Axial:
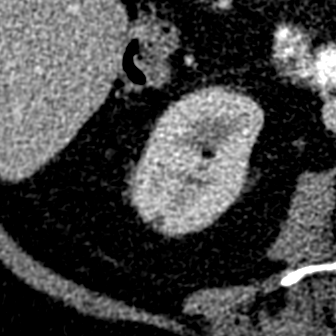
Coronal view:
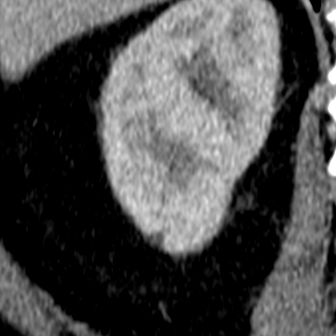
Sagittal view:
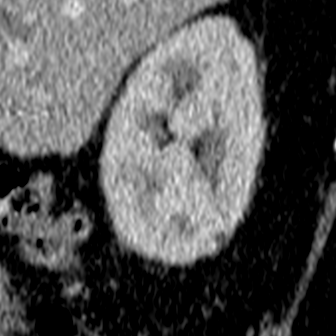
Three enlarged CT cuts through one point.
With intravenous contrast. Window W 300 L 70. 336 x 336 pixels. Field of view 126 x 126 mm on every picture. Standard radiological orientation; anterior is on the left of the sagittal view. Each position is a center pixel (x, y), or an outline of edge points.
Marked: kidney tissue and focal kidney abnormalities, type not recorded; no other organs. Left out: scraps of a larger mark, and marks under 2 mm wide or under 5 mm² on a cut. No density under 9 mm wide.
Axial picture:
Right kidney tissue: outline (204, 89) (224, 89) (228, 91) (236, 91) (237, 94) (252, 99) (253, 102) (258, 103) (264, 115) (264, 125) (260, 133) (260, 139) (254, 144) (252, 155) (248, 157) (248, 179) (244, 185) (244, 189) (238, 193) (236, 201) (233, 202) (228, 209) (214, 221) (212, 225) (200, 229) (193, 229) (190, 233) (173, 235) (162, 229) (165, 223) (162, 217) (158, 216) (156, 221) (151, 221) (145, 219) (143, 217) (143, 213) (137, 209) (137, 205) (135, 203) (135, 192) (131, 189) (131, 176) (135, 174) (135, 168) (139, 164) (139, 160) (141, 160) (145, 154) (147, 142) (151, 140) (153, 128) (159, 122) (163, 113) (170, 106) (179, 102) (182, 98) (195, 94) (197, 91), at the level of its lower pole.
- Abnormality of the right kidney, at center (160, 221); smaller than 5 mm in this plane.
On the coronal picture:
Right kidney tissue: outline (181, 0) (265, 0) (273, 8) (278, 26) (279, 85) (276, 94) (274, 120) (270, 127) (267, 140) (261, 148) (259, 155) (247, 167) (246, 170) (240, 174) (236, 186) (231, 192) (228, 211) (215, 236) (198, 251) (189, 252) (184, 256) (176, 256) (163, 247) (162, 245) (164, 238) (161, 235) (150, 236) (146, 235) (142, 231) (135, 219) (123, 207) (119, 198) (115, 194) (111, 176) (107, 170) (103, 134) (104, 113) (102, 110) (102, 104) (106, 83) (111, 74) (111, 69) (115, 60) (127, 52) (126, 49) (133, 39) (147, 31) (161, 16) (167, 12) (169, 8).
- Abnormality of the right kidney, at center (159, 239); under 5 mm on this cut.
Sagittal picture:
Right kidney tissue: outline (210, 18) (226, 19) (234, 24) (239, 35) (251, 46) (257, 56) (262, 119) (262, 135) (257, 171) (245, 205) (245, 211) (237, 222) (234, 230) (229, 235) (220, 235) (217, 237) (219, 243) (218, 250) (190, 263) (165, 263) (160, 260) (150, 259) (147, 256) (126, 246) (121, 241) (114, 227) (109, 205) (104, 192) (101, 174) (101, 161) (104, 150) (105, 135) (112, 115) (117, 109) (129, 81) (140, 66) (144, 57) (166, 40) (170, 39) (176, 33) (186, 30) (191, 24) (202, 22).
- Right renal abnormality, at center (221, 239); smaller than 5 mm in this plane.
The abnormality at center (160, 221) (axial), center (159, 239) (coronal) and center (221, 239) (sagittal) is one and the same: right kidney, posterolateral lower pole, axial size under 5 mm.